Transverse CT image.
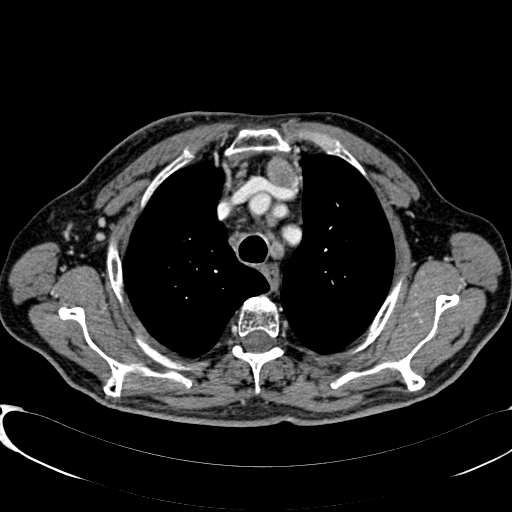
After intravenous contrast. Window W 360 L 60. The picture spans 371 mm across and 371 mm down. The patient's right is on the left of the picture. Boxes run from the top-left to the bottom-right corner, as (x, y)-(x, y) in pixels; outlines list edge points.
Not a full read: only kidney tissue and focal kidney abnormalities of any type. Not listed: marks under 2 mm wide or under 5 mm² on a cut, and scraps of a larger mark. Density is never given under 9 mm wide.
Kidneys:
This slice is roughly 20 cm above the level of the kidneys and shows no kidney.